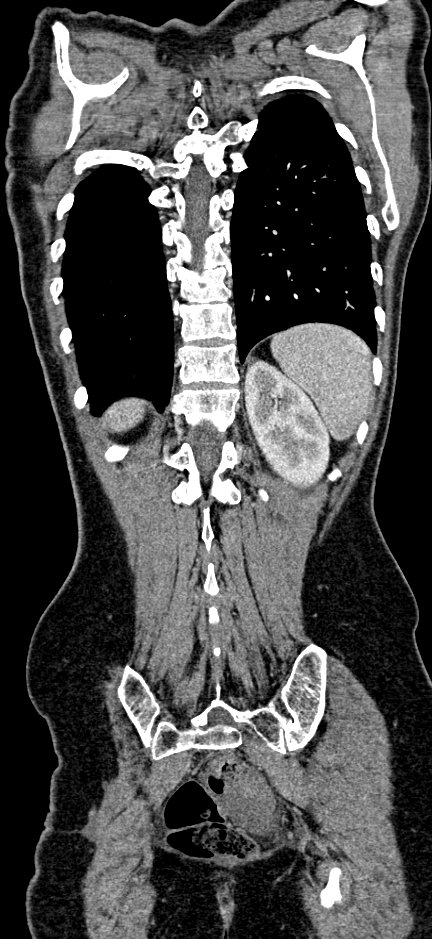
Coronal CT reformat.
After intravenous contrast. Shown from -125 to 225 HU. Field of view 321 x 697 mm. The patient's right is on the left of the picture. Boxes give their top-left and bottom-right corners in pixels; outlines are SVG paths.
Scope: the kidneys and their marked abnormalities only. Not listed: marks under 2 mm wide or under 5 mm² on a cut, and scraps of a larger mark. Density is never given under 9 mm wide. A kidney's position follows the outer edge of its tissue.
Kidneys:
The right kidney is not seen on this cut. The left renal parenchyma is at x1=243 y1=358 x2=332 y2=489.
No focal abnormality is marked in the left kidney on this image.